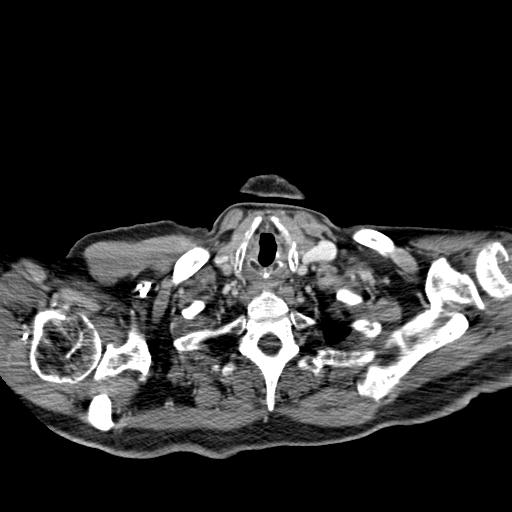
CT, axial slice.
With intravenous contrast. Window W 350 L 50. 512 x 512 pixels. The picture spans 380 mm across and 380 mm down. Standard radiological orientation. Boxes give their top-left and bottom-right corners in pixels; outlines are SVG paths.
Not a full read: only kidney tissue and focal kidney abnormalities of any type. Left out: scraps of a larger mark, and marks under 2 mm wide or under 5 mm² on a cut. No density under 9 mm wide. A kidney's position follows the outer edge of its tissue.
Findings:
No kidney is on this slice, which lies roughly 27 cm above the level of the kidney.